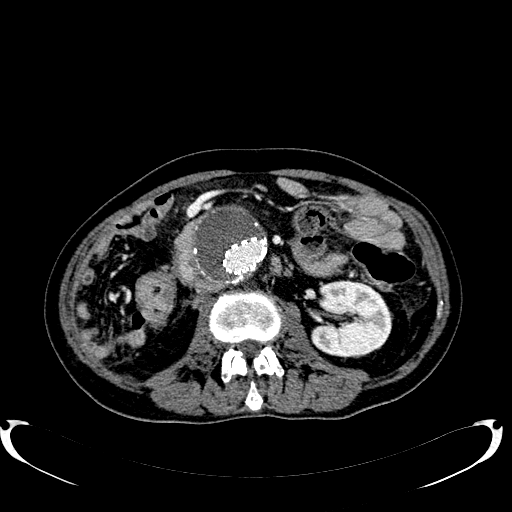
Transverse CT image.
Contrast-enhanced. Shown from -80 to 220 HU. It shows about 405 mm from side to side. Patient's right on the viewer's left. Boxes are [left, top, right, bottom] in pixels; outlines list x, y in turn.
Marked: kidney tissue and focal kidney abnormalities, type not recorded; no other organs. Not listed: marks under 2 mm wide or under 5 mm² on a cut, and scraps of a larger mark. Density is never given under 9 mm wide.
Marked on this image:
The right kidney is absent. Left kidney tissue: outline [335, 282, 357, 282, 367, 284, 381, 295, 388, 307, 392, 320, 391, 332, 389, 333, 386, 343, 381, 348, 373, 351, 372, 353, 364, 355, 363, 357, 339, 357, 338, 355, 331, 355, 325, 353, 324, 351, 317, 348, 314, 344, 314, 342, 312, 341, 312, 330, 315, 327, 331, 325, 336, 327, 337, 329, 339, 329, 345, 324, 350, 324, 351, 322, 356, 322, 359, 320, 357, 313, 353, 311, 352, 308, 338, 305, 333, 300, 330, 300, 329, 298, 325, 298, 322, 296, 320, 291, 321, 286, 323, 286, 324, 284], cut through its mid portion.
No focal abnormality is marked in the left kidney on this image.